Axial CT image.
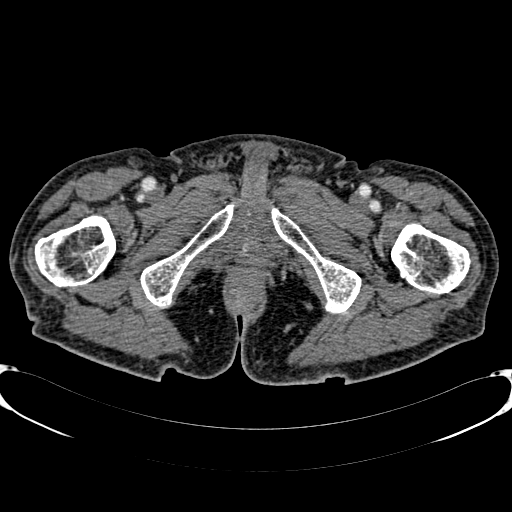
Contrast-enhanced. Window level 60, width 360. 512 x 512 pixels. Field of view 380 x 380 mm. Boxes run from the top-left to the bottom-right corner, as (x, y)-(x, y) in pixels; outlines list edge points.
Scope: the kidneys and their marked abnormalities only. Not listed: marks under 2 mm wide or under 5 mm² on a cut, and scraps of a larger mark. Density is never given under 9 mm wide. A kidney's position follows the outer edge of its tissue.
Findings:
This slice is about 25 cm below the level of the kidneys and shows no kidney.